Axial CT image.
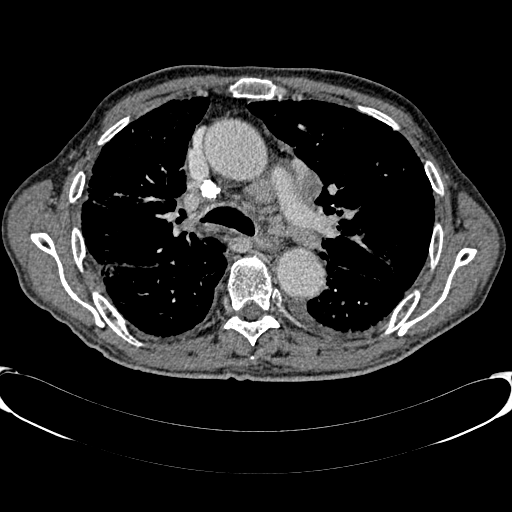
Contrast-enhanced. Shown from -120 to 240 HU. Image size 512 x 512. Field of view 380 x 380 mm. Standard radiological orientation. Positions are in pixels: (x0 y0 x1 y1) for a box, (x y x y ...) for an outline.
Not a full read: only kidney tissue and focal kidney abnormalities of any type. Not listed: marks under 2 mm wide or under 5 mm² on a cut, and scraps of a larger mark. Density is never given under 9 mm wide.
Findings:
This slice is about 17 cm above the level of the kidneys and shows no kidney.